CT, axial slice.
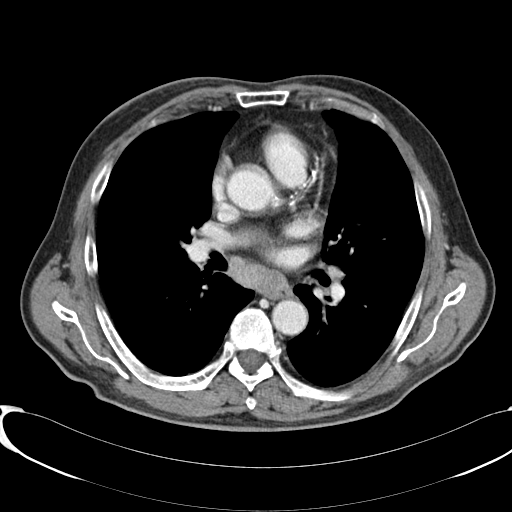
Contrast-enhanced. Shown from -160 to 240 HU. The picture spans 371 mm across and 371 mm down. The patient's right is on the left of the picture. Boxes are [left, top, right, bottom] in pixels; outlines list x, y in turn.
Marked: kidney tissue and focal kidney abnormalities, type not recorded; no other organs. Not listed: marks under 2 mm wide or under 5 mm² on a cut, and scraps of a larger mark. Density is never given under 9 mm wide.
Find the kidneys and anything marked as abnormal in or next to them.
This slice is roughly 13 cm above the level of the kidneys and shows no kidney.